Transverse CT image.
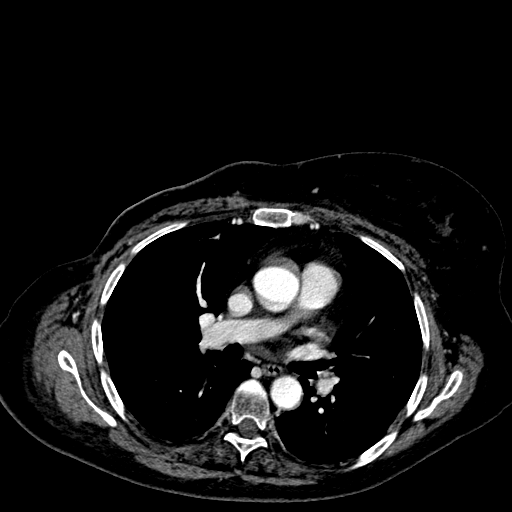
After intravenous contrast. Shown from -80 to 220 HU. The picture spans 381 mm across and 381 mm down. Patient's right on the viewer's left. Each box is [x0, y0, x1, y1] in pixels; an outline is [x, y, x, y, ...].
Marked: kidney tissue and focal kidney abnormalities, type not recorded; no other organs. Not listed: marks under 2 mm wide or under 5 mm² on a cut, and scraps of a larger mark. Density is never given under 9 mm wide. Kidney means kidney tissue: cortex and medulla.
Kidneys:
The slice lies above the level of the kidneys, by roughly 11 cm; no kidney tissue is cut.